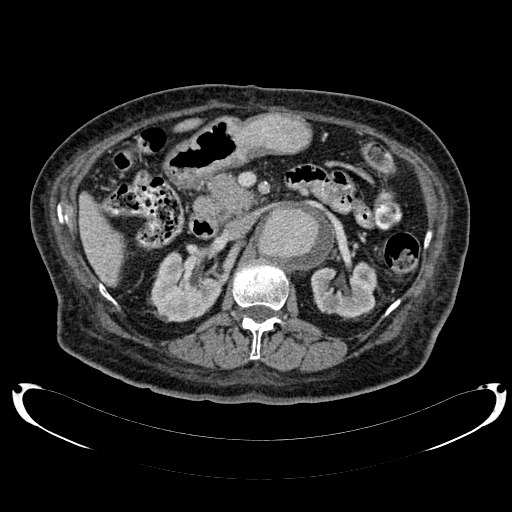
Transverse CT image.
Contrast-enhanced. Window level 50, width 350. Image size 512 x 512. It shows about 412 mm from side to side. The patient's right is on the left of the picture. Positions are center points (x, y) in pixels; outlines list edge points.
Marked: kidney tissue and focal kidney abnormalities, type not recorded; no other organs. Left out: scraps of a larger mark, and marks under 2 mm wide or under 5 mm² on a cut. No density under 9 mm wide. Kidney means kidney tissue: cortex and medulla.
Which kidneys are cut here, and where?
Right kidney tissue: outline (172, 253) (178, 254) (181, 259) (180, 265) (183, 271) (182, 282) (186, 289) (188, 287) (197, 289) (201, 282) (207, 277) (215, 279) (221, 284) (220, 295) (207, 312) (200, 316) (181, 322) (170, 321) (166, 315) (160, 315) (152, 300) (152, 289) (159, 268) (164, 259). Left kidney tissue: outline (359, 263) (365, 263) (366, 265) (372, 267) (375, 272) (375, 277) (377, 278) (377, 286) (375, 287) (373, 292) (375, 306) (372, 311) (358, 318) (345, 318) (339, 316) (336, 313) (328, 313) (327, 311) (322, 312) (314, 302) (311, 282) (313, 273) (318, 270) (321, 270) (322, 268) (329, 268) (330, 270) (333, 270) (335, 272) (335, 276) (329, 283) (329, 285) (333, 288) (334, 293) (341, 291) (343, 295) (346, 295) (350, 290) (349, 279) (352, 275) (355, 266).
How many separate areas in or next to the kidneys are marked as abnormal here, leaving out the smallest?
Four.
The right kidney has a lesion of 8 x 4 mm, at center (151, 302).
Lesion of the right kidney, at center (161, 317); only its edge is cut here.
Lesion of the left kidney, at center (325, 312); smaller than 5 mm in this plane.
9 x 8 mm lesion of the left kidney, anterolateral part, at center (364, 275).